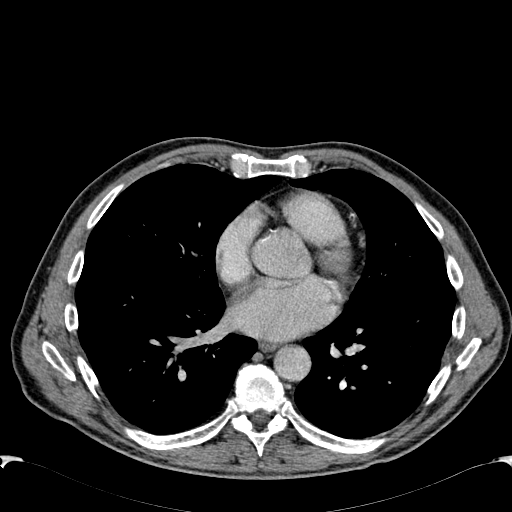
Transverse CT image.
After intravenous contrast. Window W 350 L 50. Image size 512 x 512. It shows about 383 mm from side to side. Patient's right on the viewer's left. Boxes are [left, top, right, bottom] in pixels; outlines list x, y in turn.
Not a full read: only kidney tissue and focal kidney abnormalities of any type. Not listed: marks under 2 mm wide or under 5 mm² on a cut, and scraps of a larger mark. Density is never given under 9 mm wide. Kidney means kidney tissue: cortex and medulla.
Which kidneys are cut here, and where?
The slice lies above the level of the kidneys, by roughly 9 cm; no kidney tissue is cut.
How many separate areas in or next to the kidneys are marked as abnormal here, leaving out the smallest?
None.